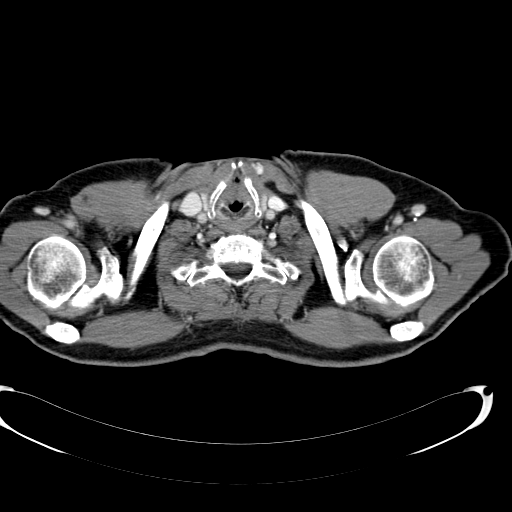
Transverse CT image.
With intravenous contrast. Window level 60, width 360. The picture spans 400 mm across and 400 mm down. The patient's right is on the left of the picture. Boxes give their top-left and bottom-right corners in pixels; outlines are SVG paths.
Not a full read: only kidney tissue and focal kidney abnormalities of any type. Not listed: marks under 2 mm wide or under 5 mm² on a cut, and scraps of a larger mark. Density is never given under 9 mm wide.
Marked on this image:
This slice is about 31 cm above the level of the kidney and shows no kidney.